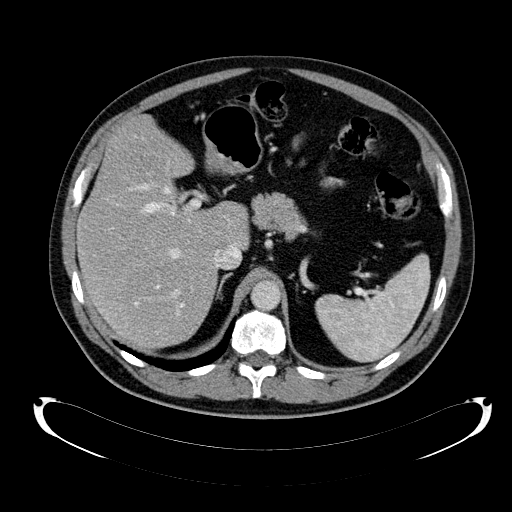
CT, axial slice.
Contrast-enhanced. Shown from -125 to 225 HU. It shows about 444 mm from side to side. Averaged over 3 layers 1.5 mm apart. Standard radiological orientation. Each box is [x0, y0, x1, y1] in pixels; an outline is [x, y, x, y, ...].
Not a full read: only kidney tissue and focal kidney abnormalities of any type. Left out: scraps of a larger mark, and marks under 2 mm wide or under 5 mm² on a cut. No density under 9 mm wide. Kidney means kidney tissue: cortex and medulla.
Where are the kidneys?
The slice lies above the level of the kidneys, by less than 3 cm; no kidney tissue is cut.
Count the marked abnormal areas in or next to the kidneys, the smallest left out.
None.